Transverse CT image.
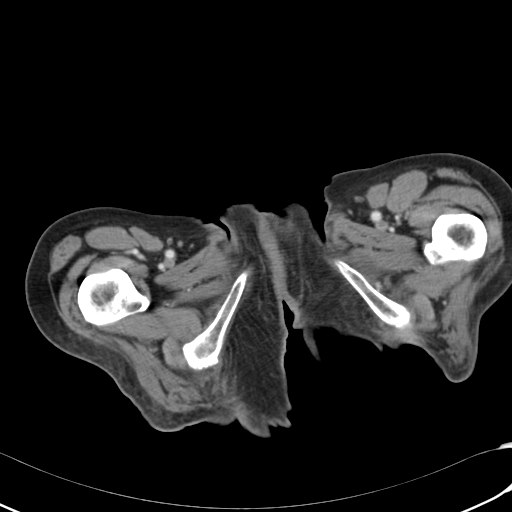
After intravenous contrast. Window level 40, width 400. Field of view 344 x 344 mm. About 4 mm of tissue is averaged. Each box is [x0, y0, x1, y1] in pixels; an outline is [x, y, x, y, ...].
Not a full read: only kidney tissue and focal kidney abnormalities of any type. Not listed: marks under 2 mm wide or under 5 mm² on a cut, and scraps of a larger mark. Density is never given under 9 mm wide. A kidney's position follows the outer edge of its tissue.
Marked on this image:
The slice lies below the level of the kidneys, by roughly 22 cm; no kidney tissue is cut.